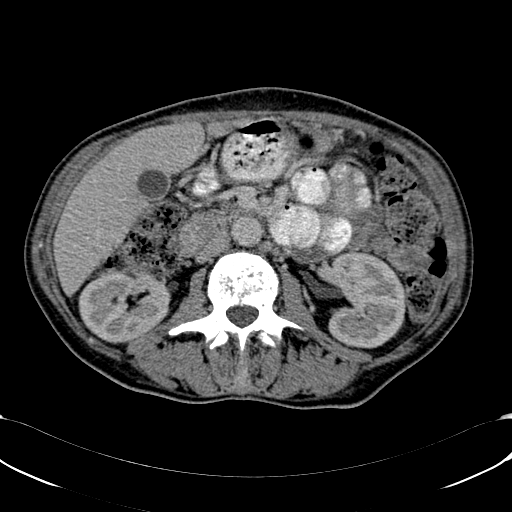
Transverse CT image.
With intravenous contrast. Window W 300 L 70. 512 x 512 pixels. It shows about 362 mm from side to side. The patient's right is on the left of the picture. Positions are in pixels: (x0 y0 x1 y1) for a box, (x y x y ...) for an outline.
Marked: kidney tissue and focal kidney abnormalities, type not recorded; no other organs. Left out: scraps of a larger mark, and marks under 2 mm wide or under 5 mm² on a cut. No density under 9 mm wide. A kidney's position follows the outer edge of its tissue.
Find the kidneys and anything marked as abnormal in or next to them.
Right kidney tissue: (77 272 171 344). The left renal parenchyma is at (326 251 407 350); the slice crosses its mid portion.
No focal lesion is recorded in either kidney on this cut.